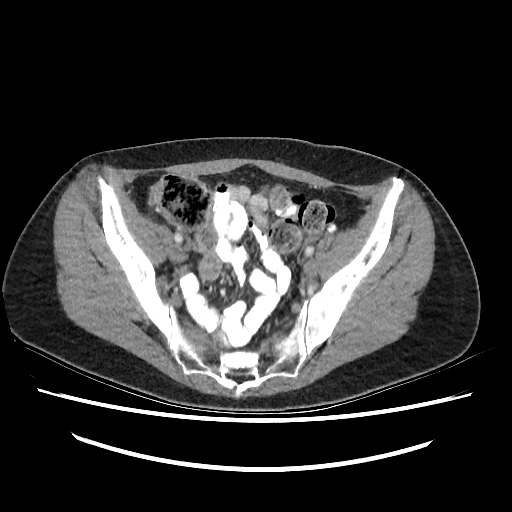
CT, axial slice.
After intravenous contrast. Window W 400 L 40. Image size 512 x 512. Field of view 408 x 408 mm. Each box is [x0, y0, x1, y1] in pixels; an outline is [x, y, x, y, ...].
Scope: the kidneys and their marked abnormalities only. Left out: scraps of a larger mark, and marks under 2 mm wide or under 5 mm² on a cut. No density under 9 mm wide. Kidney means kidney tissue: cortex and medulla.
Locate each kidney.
This slice is about 12 cm below the level of the kidneys and shows no kidney.
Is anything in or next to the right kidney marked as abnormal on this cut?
No.
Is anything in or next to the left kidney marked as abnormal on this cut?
No.